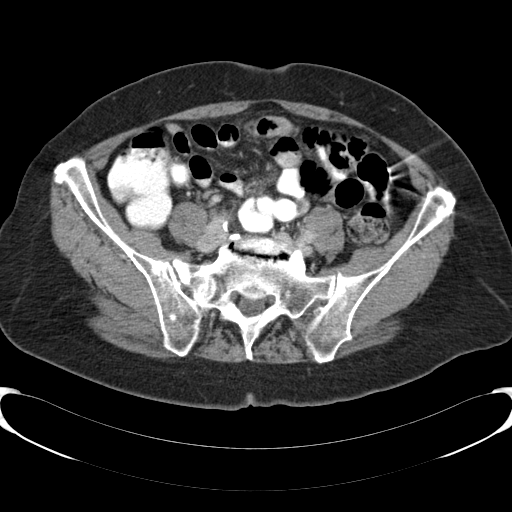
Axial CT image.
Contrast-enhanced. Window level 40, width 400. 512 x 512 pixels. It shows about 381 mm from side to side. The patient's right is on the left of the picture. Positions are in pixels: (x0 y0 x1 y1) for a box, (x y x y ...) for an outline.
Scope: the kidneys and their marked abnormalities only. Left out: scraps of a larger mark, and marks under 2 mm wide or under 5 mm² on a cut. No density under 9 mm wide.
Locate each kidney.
The slice lies below the level of the kidneys, by about 3 cm; no kidney tissue is cut.
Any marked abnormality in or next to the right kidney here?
No.
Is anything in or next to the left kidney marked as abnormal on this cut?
No.